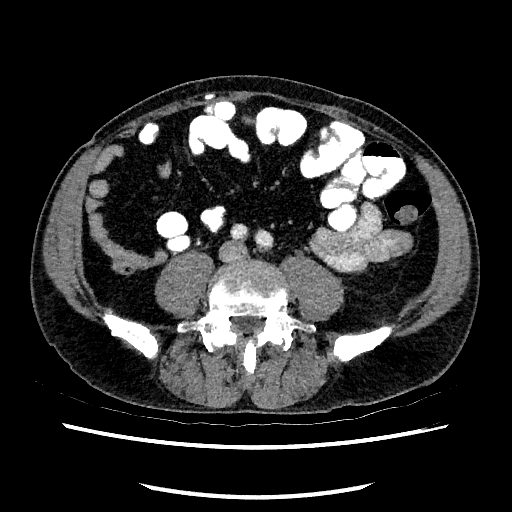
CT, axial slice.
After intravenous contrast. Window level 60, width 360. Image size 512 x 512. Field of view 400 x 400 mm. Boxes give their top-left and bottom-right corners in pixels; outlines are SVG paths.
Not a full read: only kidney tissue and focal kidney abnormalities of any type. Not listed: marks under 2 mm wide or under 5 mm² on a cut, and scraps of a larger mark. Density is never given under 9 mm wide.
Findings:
The slice lies below the level of the kidneys, by roughly 4 cm; no kidney tissue is cut.